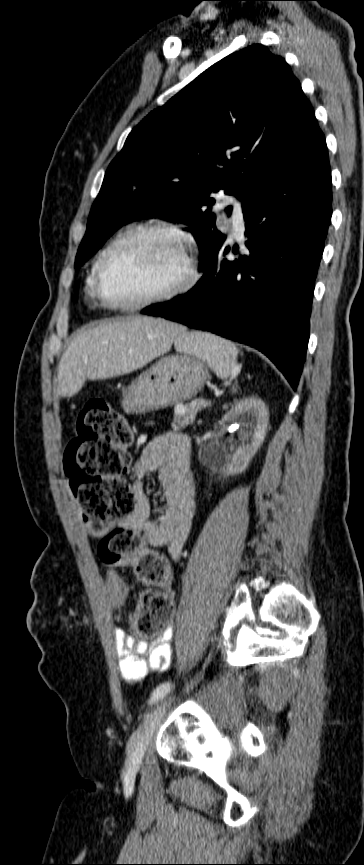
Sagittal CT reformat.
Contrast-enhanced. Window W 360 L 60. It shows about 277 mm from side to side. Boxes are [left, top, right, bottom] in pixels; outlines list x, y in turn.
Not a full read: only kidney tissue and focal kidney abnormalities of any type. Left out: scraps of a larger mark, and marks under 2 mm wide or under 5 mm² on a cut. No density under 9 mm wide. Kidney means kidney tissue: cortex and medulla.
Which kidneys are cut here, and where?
Left kidney tissue: outline [246, 397, 259, 397, 269, 411, 269, 423, 267, 425, 265, 436, 261, 441, 261, 444, 253, 460, 245, 470, 233, 476, 226, 471, 233, 465, 236, 450, 250, 439, 256, 422, 253, 420, 254, 418, 249, 413, 240, 413, 237, 417, 224, 416].
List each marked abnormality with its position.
The left kidney shows no marked focal lesion here.